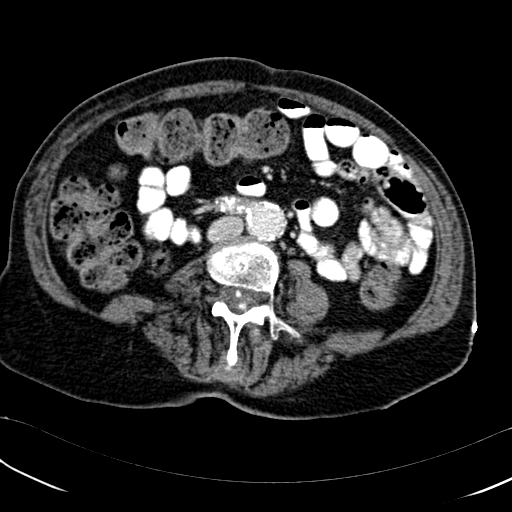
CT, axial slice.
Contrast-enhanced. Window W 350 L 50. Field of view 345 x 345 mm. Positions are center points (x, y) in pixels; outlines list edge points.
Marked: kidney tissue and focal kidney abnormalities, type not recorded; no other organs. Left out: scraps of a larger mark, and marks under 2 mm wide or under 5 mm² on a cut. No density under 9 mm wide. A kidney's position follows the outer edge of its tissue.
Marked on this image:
No kidney is on this slice, which lies less than 3 cm below the level of the kidney.